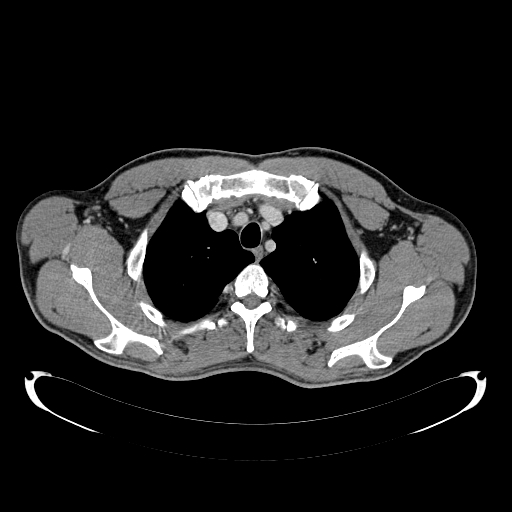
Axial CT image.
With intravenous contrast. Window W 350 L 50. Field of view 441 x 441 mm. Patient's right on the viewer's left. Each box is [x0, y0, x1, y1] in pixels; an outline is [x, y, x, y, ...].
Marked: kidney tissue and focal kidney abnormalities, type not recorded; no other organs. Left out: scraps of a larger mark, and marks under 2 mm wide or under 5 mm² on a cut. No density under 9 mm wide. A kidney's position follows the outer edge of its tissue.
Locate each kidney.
No kidney is on this slice, which lies about 25 cm above the level of the kidneys.
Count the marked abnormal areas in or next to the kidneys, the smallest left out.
None.